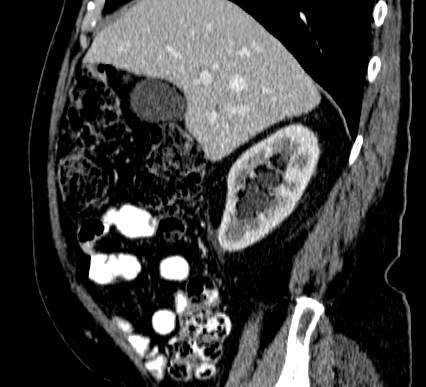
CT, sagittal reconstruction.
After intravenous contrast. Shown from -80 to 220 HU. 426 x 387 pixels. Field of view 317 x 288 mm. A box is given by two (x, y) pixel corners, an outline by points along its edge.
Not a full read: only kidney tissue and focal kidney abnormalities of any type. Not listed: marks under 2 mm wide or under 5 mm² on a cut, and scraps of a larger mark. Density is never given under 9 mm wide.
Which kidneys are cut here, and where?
Right kidney tissue: (216, 121)-(321, 254).
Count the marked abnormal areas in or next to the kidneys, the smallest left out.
None.
The right kidney shows no marked lesion here.